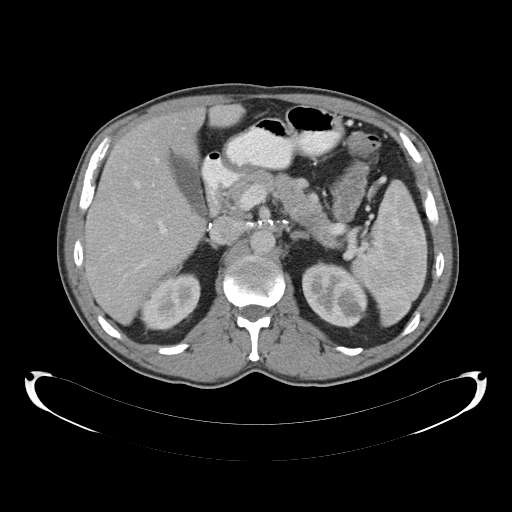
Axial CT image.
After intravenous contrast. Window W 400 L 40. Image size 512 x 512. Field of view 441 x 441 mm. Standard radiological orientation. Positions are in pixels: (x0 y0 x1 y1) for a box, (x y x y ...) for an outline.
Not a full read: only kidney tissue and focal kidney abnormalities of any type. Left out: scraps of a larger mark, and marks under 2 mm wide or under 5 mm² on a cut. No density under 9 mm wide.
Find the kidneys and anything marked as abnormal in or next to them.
Right kidney tissue: outline (186 274 194 275 200 282 201 293 195 309 187 317 182 319 178 324 174 325 170 329 152 329 151 327 147 327 142 319 142 310 145 301 148 302 151 299 151 291 161 281 167 279 168 277 175 280 180 275), at the level of its upper pole. Left kidney tissue: outline (318 264 334 265 346 269 365 291 367 297 367 308 363 312 363 317 359 321 359 323 349 327 334 325 326 322 310 307 304 295 302 279 304 272 308 268), cut through its upper pole.